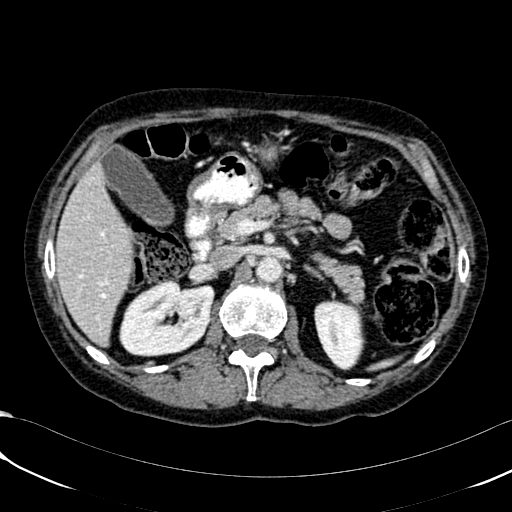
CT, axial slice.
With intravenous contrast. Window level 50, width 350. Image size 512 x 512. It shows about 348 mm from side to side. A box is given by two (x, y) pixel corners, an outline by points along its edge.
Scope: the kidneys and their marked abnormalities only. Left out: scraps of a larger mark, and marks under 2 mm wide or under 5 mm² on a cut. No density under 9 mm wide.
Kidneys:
Right kidney (118, 280)-(217, 358). The left renal parenchyma is at (313, 302)-(365, 372); the slice crosses its upper third.
No focal lesion is recorded in either kidney on this cut.